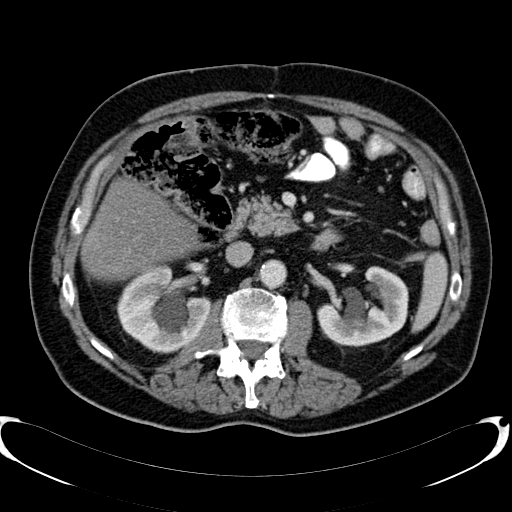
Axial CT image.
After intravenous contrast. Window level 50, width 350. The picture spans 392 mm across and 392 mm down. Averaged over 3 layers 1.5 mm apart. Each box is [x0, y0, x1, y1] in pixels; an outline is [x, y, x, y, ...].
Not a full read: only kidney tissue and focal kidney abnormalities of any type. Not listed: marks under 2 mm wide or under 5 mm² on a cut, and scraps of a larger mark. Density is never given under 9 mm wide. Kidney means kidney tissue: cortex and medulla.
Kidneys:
Right kidney [116, 264, 212, 353]. Left kidney [317, 264, 411, 348]; the slice crosses its interpolar region.
No focal abnormality is marked in the right kidney on this image.